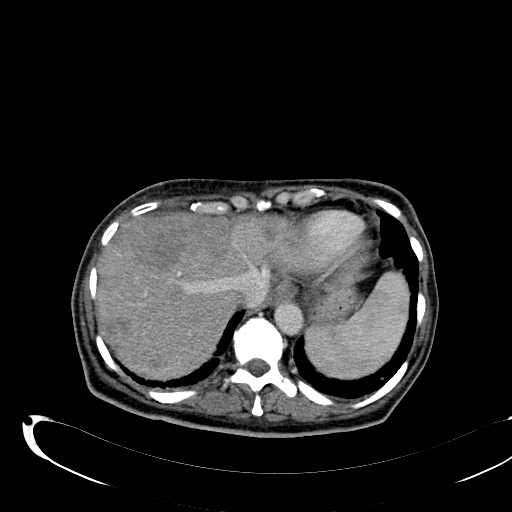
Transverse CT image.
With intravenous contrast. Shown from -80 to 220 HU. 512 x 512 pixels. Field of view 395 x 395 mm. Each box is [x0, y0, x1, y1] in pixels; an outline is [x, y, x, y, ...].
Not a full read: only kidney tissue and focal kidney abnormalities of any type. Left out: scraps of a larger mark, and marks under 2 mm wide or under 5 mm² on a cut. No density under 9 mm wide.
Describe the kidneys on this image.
No kidney is on this slice, which lies less than 3 cm above the level of the kidneys.